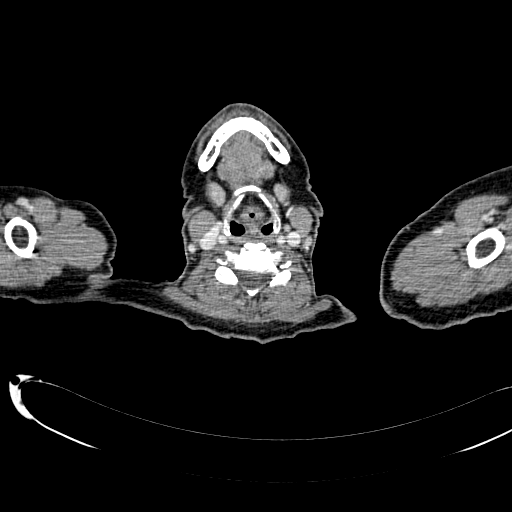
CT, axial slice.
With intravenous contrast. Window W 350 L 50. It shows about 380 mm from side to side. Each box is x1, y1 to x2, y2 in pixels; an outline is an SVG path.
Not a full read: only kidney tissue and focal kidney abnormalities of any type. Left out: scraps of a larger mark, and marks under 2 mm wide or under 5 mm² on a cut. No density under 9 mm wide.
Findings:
The slice lies above the level of the kidneys, by about 29 cm; no kidney tissue is cut.